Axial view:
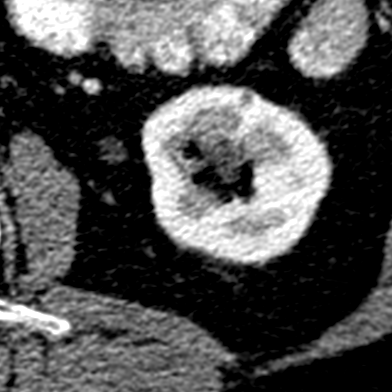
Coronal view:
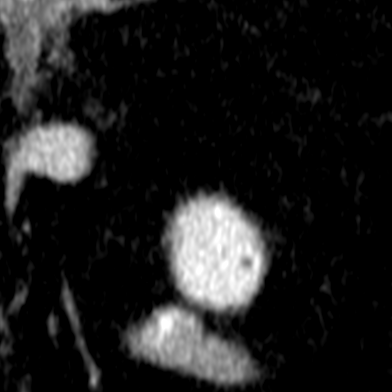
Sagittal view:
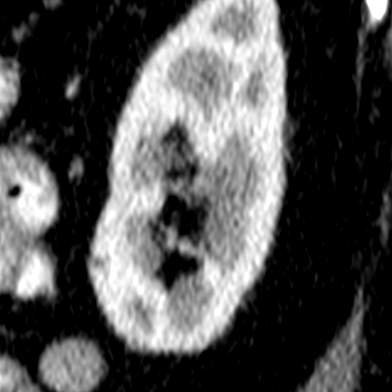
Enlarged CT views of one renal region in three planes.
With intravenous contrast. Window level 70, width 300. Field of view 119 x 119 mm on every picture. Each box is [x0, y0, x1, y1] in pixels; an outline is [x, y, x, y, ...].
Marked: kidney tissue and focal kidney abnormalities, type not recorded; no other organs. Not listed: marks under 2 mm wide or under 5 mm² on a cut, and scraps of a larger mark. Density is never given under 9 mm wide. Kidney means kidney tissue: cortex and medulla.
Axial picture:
Left kidney tissue: outline [212, 84, 245, 87, 248, 93, 238, 101, 242, 108, 246, 109, 253, 106, 255, 104, 255, 97, 259, 96, 262, 99, 267, 99, 271, 104, 287, 109, 289, 113, 294, 114, 298, 118, 304, 119, 305, 125, 318, 138, 321, 138, 326, 148, 326, 154, 331, 158, 331, 182, 326, 186, 326, 192, 321, 204, 314, 211, 314, 218, 311, 224, 307, 226, 307, 230, 286, 251, 281, 251, 277, 258, 270, 258, 266, 261, 257, 261, 255, 263, 249, 261, 227, 261, 224, 258, 217, 258, 213, 253, 189, 248, 187, 244, 175, 241, 162, 228, 159, 216, 155, 214, 155, 208, 152, 203, 152, 174, 149, 164, 145, 162, 145, 150, 142, 146, 142, 130, 145, 126, 145, 119, 155, 109, 170, 103, 172, 99, 177, 99, 182, 94, 187, 94, 190, 89, 210, 86]; the slice crosses its lower third.
5 mm focal lesion of the left kidney, anterior part, at [236, 92, 257, 111].
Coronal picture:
Left kidney tissue: outline [194, 197, 223, 197, 233, 202, 258, 229, 267, 253, 267, 263, 264, 278, 259, 284, 254, 298, 243, 309, 203, 309, 186, 299, 173, 279, 170, 245, 166, 239, 166, 232, 170, 227, 173, 213, 184, 202].
Focal lesion of the left kidney, lateral part, 6 mm, at [237, 254, 257, 273].
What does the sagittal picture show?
Left kidney tissue: outline [201, 0, 276, 0, 280, 37, 287, 63, 285, 190, 281, 196, 278, 219, 275, 229, 271, 234, 268, 253, 261, 263, 258, 278, 251, 284, 250, 289, 244, 293, 239, 308, 233, 314, 219, 338, 213, 341, 206, 349, 192, 355, 152, 355, 142, 350, 130, 349, 123, 340, 118, 338, 109, 324, 97, 298, 91, 274, 92, 271, 107, 269, 109, 258, 93, 254, 94, 239, 98, 222, 108, 198, 109, 166, 113, 160, 116, 129, 124, 113, 128, 99, 147, 60, 153, 55, 155, 49].
6 mm focal lesion of the left kidney, anterior lower third, at [90, 253, 112, 273].
Axial [236, 92, 257, 111], coronal [237, 254, 257, 273] and sagittal [90, 253, 112, 273] show the same focal lesion: left kidney, anterior lower third, 5 mm wide, 5 mm deep and 5 mm tall on these cuts.